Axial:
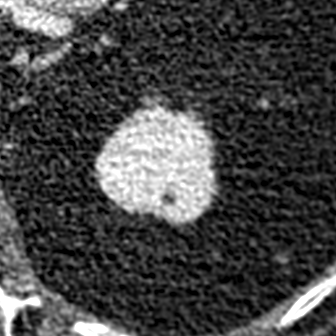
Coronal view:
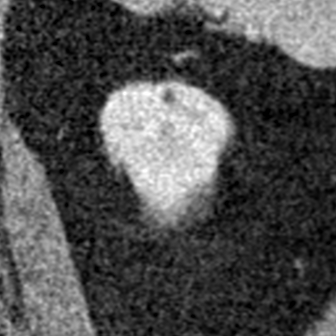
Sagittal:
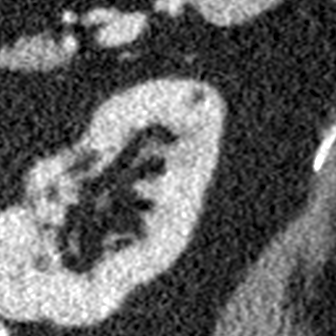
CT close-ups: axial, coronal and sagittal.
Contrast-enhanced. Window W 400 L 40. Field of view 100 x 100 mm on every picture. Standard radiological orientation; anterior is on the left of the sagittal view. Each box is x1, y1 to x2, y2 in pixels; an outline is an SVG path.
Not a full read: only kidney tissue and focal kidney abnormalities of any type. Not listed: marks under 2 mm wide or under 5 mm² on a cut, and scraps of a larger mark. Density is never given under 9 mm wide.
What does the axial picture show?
Left kidney x1=96 y1=102 x2=219 y2=223, at the level of its upper third.
Abnormality of the left kidney, posterior part, 5 mm, at x1=160 y1=186 x2=178 y2=208.
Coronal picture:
Left kidney tissue: x1=99 y1=77 x2=233 y2=220.
Abnormality of the left kidney, at x1=161 y1=87 x2=178 y2=107; under 5 mm on this cut.
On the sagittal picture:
The left renal parenchyma is at x1=0 y1=72 x2=228 y2=330.
Left renal abnormality, at x1=188 y1=87 x2=207 y2=107; under 5 mm on this cut.
Axial x1=160 y1=186 x2=178 y2=208, coronal x1=161 y1=87 x2=178 y2=107 and sagittal x1=188 y1=87 x2=207 y2=107 show the same abnormality: left kidney, posterior upper third, 4 mm wide, 5 mm deep and 5 mm tall on these cuts.